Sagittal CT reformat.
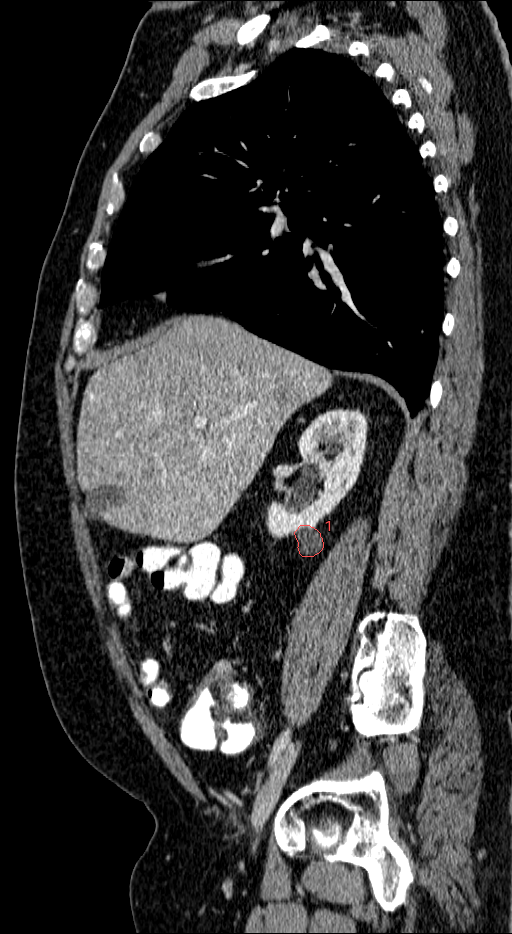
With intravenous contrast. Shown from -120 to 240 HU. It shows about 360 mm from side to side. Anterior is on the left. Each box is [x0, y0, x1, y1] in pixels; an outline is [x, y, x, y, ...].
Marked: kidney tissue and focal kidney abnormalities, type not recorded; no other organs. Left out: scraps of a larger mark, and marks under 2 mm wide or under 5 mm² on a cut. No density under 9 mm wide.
Right kidney tissue: outline [332, 409, 356, 409, 366, 416, 366, 448, 364, 450, 363, 461, 360, 467, 360, 471, 358, 473, 357, 480, 346, 495, 346, 497, 317, 522, 315, 529, 310, 529, 308, 527, 302, 527, 298, 531, 293, 531, 284, 538, 278, 538, 274, 536, 269, 529, 269, 510, 272, 505, 274, 503, 279, 503, 289, 510, 292, 514, 298, 514, 302, 510, 307, 508, 314, 501, 316, 501, 324, 489, 324, 477, 321, 473, 320, 463, 326, 463, 330, 461, 343, 448, 337, 440, 334, 440, 332, 442, 328, 442, 324, 446, 321, 446, 319, 448, 319, 459, 316, 459, 313, 461, 311, 459, 306, 460, 300, 454, 299, 441, 304, 431, 309, 427, 309, 425, 317, 416].
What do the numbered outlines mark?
1. The right kidney has an abnormality of 21 x 18 mm, lower pole, about 15 HU inside, near water density.